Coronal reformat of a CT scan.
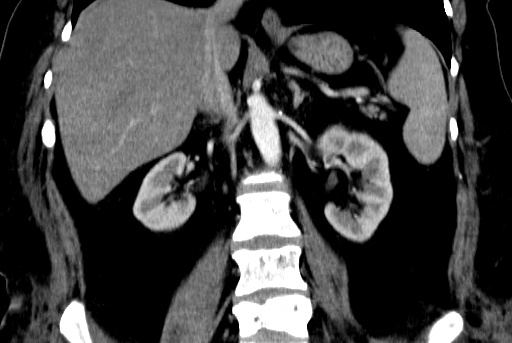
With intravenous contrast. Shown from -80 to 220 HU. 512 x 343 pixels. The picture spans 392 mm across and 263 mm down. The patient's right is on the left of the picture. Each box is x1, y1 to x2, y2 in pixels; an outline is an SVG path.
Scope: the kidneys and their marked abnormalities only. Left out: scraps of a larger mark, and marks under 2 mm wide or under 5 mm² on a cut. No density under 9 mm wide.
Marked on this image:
Right kidney tissue: x1=131 y1=151 x2=197 y2=233. Left kidney x1=315 y1=125 x2=395 y2=244.
No focal abnormality is marked in either kidney on this image.